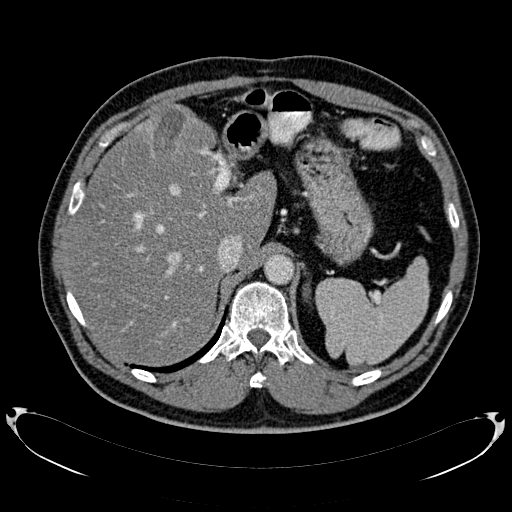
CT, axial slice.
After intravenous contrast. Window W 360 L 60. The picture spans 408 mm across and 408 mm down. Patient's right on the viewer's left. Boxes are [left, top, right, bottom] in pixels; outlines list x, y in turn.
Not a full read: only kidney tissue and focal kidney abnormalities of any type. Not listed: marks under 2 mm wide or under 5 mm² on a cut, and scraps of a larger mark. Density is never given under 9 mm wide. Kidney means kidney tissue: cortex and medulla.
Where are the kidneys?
This slice is roughly 3 cm above the level of the kidneys and shows no kidney.
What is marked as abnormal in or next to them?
None.